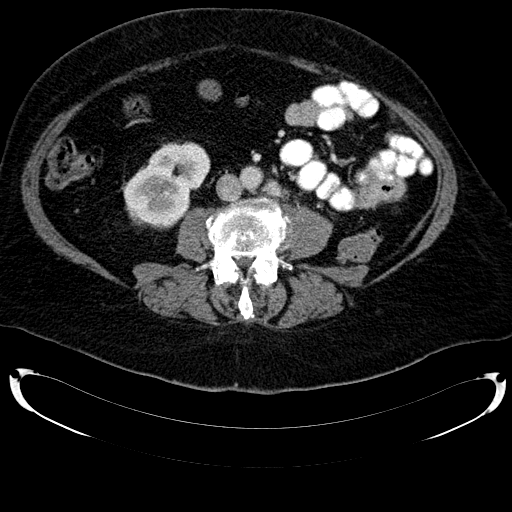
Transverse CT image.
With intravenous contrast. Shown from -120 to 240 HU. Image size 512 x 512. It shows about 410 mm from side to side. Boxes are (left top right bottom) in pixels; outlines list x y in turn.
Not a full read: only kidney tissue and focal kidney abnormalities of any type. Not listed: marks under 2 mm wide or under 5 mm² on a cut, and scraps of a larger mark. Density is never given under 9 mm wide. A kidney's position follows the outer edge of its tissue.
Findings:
The right renal parenchyma is at (123 141 211 226). The left renal fossa holds no kidney.
The right kidney shows no marked lesion here.